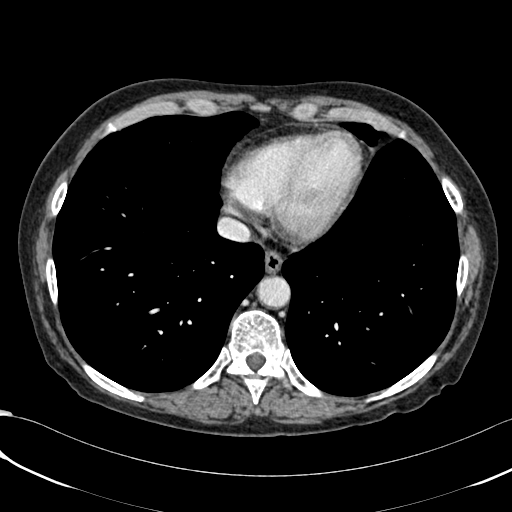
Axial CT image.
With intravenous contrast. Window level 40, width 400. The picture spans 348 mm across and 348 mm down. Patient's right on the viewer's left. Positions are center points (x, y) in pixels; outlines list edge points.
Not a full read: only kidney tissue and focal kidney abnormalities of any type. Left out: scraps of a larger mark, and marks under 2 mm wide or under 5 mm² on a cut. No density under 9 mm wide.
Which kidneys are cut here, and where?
No kidney is on this slice, which lies roughly 7 cm above the level of the kidneys.
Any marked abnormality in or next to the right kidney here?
No.
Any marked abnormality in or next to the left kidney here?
No.